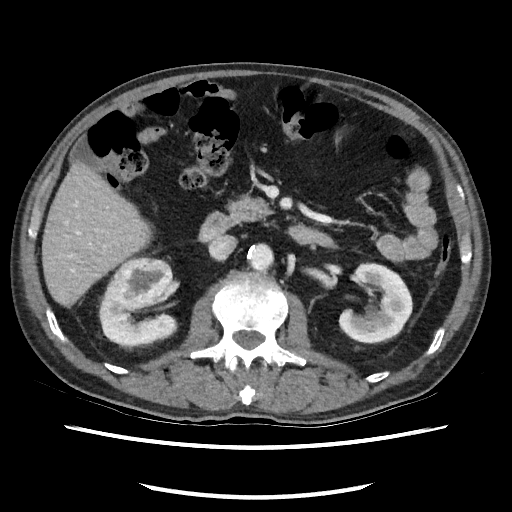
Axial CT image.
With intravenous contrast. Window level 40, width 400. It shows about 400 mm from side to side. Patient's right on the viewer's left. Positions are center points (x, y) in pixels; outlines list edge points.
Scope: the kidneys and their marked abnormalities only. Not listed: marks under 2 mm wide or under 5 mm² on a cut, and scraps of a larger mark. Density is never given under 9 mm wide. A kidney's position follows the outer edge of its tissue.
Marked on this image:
Right kidney tissue: outline (141, 258) (149, 258) (164, 262) (169, 267) (173, 275) (173, 279) (168, 290) (161, 297) (152, 300) (140, 306) (137, 309) (131, 310) (129, 312) (130, 320) (133, 323) (139, 323) (148, 318) (153, 318) (160, 315) (168, 315) (174, 318) (176, 322) (176, 328) (169, 336) (157, 339) (151, 343) (136, 346) (124, 346) (114, 343) (106, 337) (102, 329) (100, 309) (105, 292) (113, 276) (127, 262); the slice crosses its mid portion. Left kidney tissue: outline (362, 264) (381, 265) (392, 270) (394, 273) (399, 275) (399, 277) (406, 284) (412, 298) (411, 315) (404, 324) (401, 332) (395, 335) (394, 337) (387, 340) (382, 340) (381, 342) (358, 342) (357, 340) (349, 337) (344, 333) (339, 325) (339, 317) (346, 310) (351, 310) (354, 314) (358, 316) (365, 316) (369, 312) (377, 311) (380, 309) (381, 300) (383, 299) (384, 294) (383, 290) (379, 287) (374, 287) (373, 285) (358, 283) (356, 280) (356, 270) (358, 266), cut through its mid portion.
The right kidney has a focal lesion of 2.9 x 2.0 cm, anterior part, outline (137, 268) (144, 271) (152, 271) (153, 272) (156, 270) (161, 271) (163, 272) (163, 276) (160, 278) (159, 281) (157, 281) (153, 284) (151, 286) (151, 289) (147, 292) (143, 292) (135, 295) (133, 292) (130, 291) (130, 286) (127, 283) (131, 277) (133, 271); mean about 25 HU, lower than the kidney tissue beside it (about 145 HU).
The left kidney shows no marked focal lesion here.